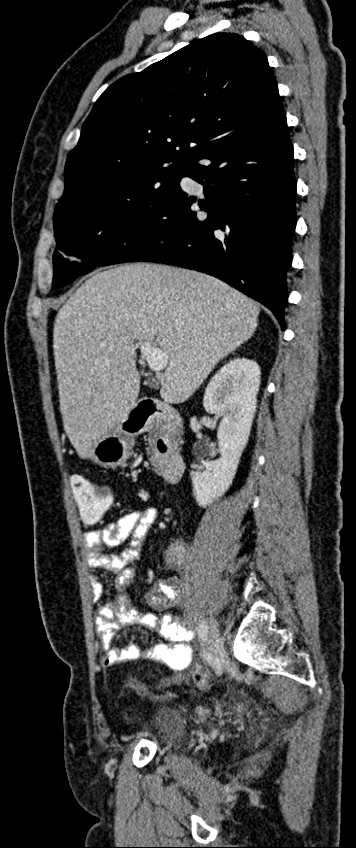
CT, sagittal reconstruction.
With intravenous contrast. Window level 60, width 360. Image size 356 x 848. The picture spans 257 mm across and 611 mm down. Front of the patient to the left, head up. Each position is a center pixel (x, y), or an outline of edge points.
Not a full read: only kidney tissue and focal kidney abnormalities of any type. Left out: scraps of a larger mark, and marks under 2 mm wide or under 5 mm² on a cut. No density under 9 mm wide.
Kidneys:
Right kidney tissue: outline (242, 357) (246, 357) (258, 363) (261, 368) (260, 379) (262, 381) (258, 388) (257, 406) (254, 421) (251, 425) (249, 439) (247, 441) (247, 446) (239, 459) (238, 469) (235, 473) (235, 477) (229, 489) (214, 498) (208, 506) (200, 506) (199, 503) (196, 501) (194, 486) (192, 484) (190, 473) (194, 469) (194, 466) (200, 460) (211, 461) (219, 457) (220, 452) (218, 446) (218, 427) (222, 419) (221, 415) (208, 413) (203, 406) (203, 398) (206, 386) (209, 381) (226, 363).
No focal abnormality is marked in the right kidney on this image.